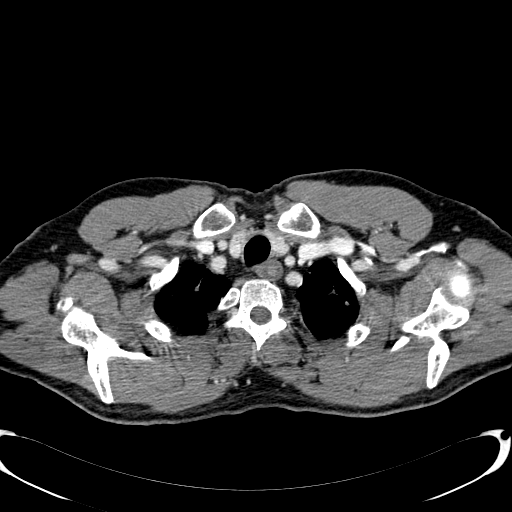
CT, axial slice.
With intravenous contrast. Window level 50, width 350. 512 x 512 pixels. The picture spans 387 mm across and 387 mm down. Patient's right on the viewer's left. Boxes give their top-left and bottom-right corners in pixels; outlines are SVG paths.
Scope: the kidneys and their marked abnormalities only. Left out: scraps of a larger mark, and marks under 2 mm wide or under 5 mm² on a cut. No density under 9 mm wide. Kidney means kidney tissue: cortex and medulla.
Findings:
No kidney is on this slice, which lies roughly 23 cm above the level of the kidney.